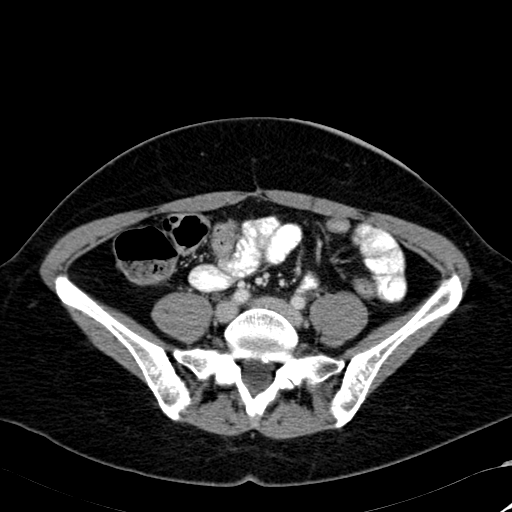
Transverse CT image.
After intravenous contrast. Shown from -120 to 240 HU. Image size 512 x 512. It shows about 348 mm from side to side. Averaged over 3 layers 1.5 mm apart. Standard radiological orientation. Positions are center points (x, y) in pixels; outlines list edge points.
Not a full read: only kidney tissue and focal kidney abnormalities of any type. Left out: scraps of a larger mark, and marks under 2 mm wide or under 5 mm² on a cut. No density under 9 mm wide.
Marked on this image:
No kidney is on this slice, which lies less than 3 cm below the level of the kidneys.